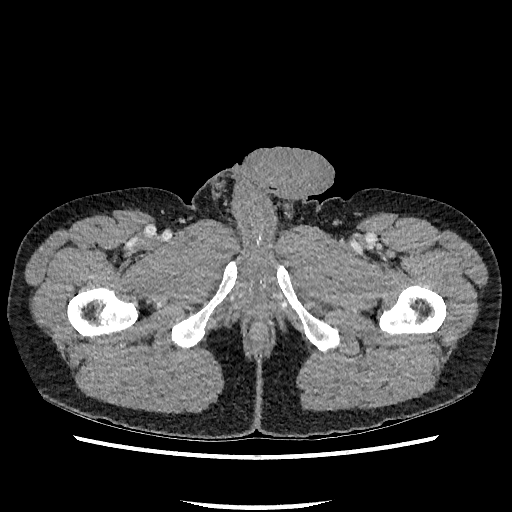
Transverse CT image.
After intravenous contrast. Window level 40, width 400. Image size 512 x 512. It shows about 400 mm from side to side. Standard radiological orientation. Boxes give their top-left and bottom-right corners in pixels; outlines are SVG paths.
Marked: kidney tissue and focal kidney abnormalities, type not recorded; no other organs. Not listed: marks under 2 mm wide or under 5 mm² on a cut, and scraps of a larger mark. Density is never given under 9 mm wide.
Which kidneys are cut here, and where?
No kidney is on this slice, which lies roughly 25 cm below the level of the kidneys.
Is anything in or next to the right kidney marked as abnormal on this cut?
No.
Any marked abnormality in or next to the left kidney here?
No.